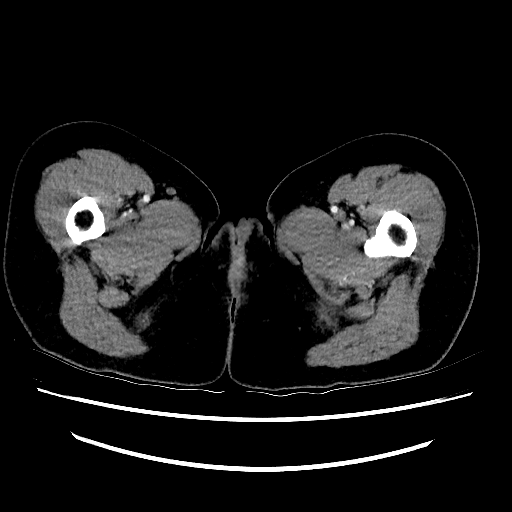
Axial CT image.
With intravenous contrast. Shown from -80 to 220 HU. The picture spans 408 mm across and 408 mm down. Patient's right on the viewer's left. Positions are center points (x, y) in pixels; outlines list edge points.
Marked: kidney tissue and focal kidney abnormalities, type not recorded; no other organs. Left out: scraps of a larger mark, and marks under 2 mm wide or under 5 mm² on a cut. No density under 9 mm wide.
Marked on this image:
No kidney is on this slice, which lies roughly 27 cm below the level of the kidneys.